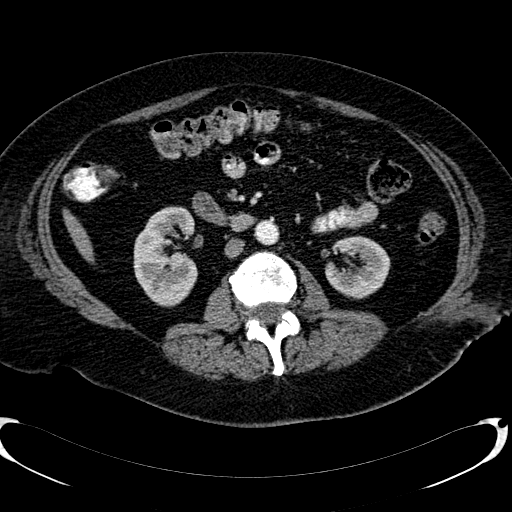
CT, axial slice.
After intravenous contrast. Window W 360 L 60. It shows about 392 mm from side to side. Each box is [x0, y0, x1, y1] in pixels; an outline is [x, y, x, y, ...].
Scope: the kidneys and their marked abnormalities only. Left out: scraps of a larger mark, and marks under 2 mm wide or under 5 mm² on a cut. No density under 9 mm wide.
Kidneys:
Right kidney tissue: outline [169, 207, 182, 207, 185, 209, 194, 221, 195, 233, 193, 236, 185, 236, 184, 232, 179, 227, 176, 226, 174, 228, 175, 234, 168, 234, 166, 236, 169, 244, 162, 248, 162, 252, 169, 259, 170, 259, 174, 253, 184, 254, 193, 261, 198, 272, 197, 280, 190, 292, 179, 305, 173, 307, 160, 305, 147, 295, 135, 273, 135, 259, 133, 254, 137, 238, 142, 233, 151, 217, 158, 211]. Left kidney tissue: outline [350, 237, 363, 237, 374, 241, 383, 248, 390, 259, 390, 271, 382, 287, 374, 293, 363, 298, 352, 298, 341, 293, 331, 284, 327, 279, 326, 275, 327, 268, 330, 264, 337, 269, 348, 273, 354, 273, 361, 269, 363, 265, 362, 263, 355, 256, 346, 252, 344, 253, 343, 251, 337, 251, 335, 249, 335, 245, 338, 242].
No focal abnormality is marked in either kidney on this image.